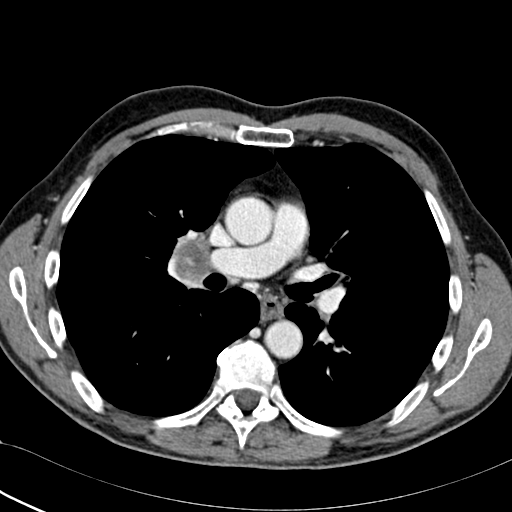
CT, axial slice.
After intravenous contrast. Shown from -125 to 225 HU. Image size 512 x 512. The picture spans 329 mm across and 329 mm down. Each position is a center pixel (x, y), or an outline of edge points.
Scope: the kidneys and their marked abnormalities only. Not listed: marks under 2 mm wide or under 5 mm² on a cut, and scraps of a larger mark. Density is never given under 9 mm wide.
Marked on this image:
This slice is roughly 15 cm above the level of the kidney and shows no kidney.